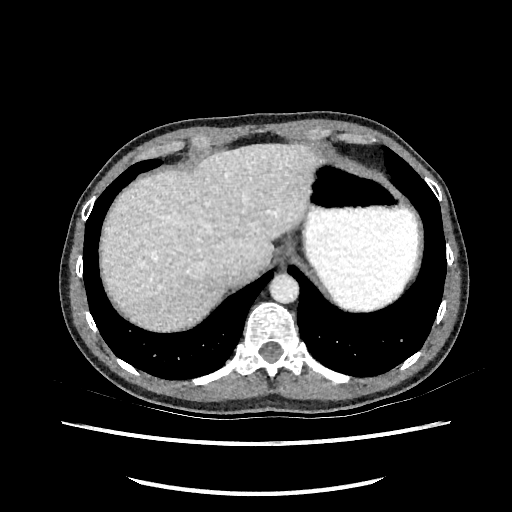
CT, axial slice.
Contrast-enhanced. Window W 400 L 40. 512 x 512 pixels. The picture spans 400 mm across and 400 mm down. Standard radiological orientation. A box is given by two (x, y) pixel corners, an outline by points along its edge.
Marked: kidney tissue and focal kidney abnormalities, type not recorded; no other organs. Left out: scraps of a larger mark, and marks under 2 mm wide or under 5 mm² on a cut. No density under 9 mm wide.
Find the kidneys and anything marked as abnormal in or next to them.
This slice is roughly 4 cm above the level of the kidneys and shows no kidney.